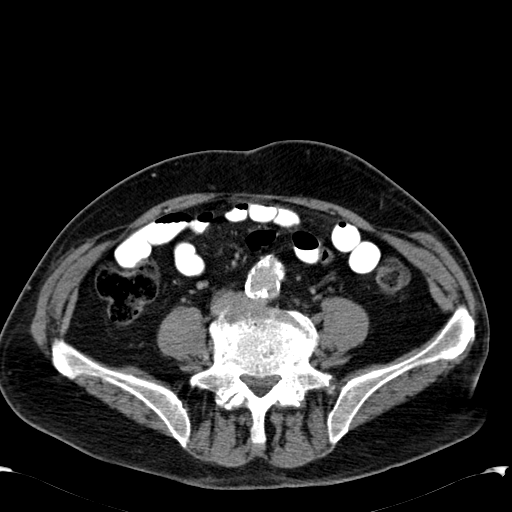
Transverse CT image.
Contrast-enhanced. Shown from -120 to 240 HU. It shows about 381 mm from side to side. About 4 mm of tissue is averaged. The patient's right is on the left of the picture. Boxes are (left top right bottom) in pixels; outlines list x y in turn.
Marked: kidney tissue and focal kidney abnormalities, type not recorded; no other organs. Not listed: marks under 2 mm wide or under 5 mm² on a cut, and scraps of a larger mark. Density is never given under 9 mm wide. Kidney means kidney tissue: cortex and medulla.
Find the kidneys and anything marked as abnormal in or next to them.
This slice is about 5 cm below the level of the kidneys and shows no kidney.